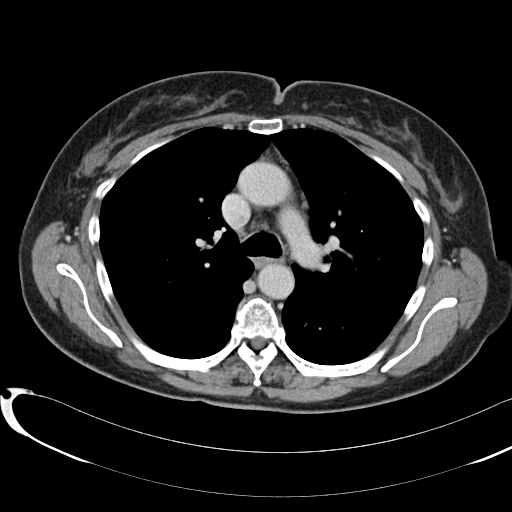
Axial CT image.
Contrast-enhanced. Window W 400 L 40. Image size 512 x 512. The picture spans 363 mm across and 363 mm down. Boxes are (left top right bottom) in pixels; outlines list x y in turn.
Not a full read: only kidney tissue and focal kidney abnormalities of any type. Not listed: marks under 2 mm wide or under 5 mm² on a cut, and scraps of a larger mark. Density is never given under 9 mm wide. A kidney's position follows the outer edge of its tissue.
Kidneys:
This slice is about 16 cm above the level of the kidneys and shows no kidney.